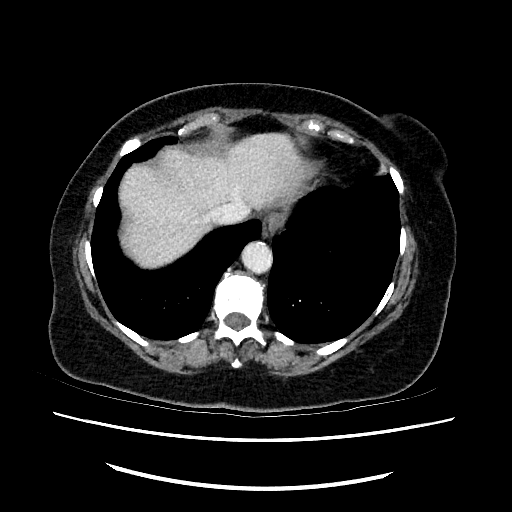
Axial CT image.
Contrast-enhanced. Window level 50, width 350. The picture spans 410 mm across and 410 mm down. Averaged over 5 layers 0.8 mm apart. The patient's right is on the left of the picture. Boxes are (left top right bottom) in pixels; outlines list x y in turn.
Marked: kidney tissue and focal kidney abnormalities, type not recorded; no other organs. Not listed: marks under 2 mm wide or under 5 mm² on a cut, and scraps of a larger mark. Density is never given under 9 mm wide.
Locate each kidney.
No kidney is on this slice, which lies about 4 cm above the level of the kidneys.
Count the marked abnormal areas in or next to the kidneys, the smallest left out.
None.